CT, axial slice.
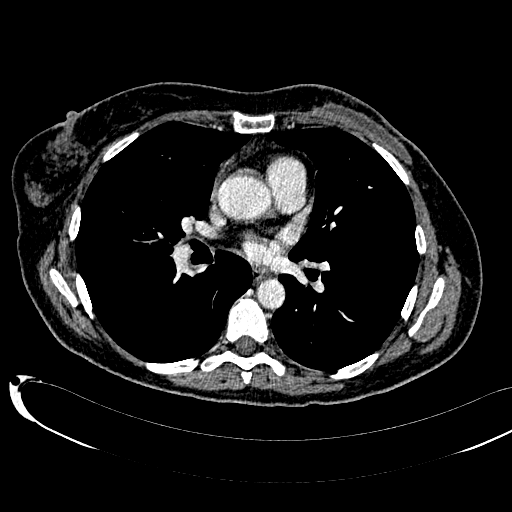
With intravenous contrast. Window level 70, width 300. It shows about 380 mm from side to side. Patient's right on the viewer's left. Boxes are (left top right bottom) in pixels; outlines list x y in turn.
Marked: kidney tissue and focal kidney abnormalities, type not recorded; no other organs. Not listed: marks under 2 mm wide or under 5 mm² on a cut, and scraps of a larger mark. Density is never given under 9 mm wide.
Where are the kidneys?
No kidney is on this slice, which lies roughly 12 cm above the level of the kidneys.
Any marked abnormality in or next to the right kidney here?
No.
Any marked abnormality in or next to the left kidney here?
No.